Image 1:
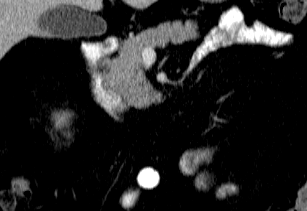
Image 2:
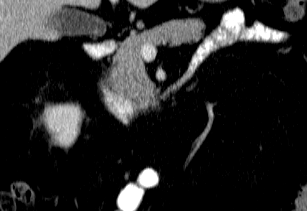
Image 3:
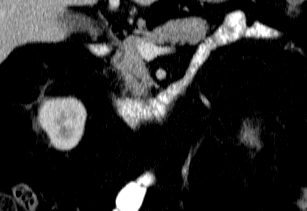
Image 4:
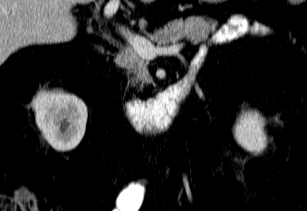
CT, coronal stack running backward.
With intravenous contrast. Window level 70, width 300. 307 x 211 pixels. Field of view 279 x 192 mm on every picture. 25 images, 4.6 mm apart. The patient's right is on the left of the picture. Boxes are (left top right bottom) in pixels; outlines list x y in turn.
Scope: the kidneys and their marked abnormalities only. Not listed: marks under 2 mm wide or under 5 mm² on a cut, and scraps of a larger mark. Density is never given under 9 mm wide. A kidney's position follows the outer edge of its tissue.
Right kidney: first seen on image 1. The left kidney comes into view on image 3. Image 3: right kidney (36 95 89 153) and left kidney (241 128 258 145). 9 x 8 mm focal lesion of the right kidney, on images 3 to 4, widest on image 4 at (58 123 70 134).
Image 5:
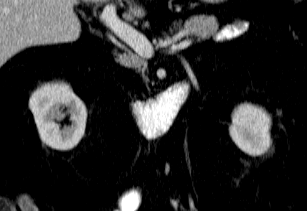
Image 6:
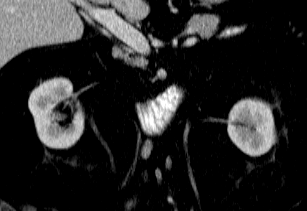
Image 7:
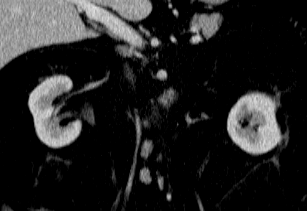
On image 7, right kidney (26 72 84 150) and left kidney (225 90 283 157).
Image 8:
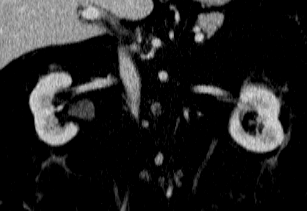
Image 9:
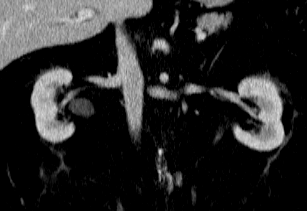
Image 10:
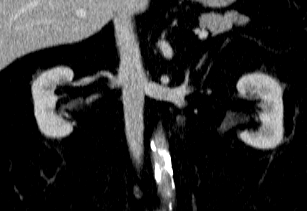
Image 8: right kidney (27 70 79 148) and left kidney (227 82 286 155). No focal lesion is marked on images 8 to 10.
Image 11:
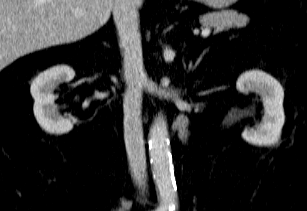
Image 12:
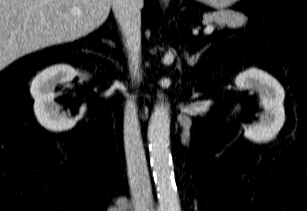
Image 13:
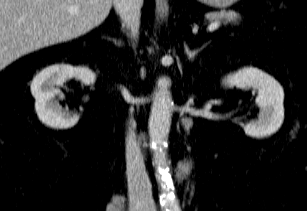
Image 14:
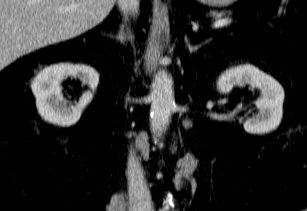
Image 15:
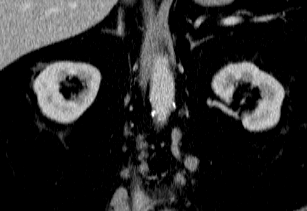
Image 11: right kidney (28 62 77 137) and left kidney (235 67 287 149). Images 11 to 15: no focal lesion recorded.
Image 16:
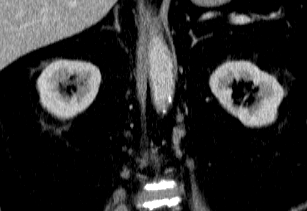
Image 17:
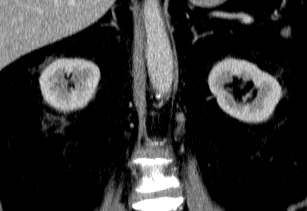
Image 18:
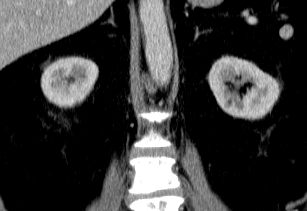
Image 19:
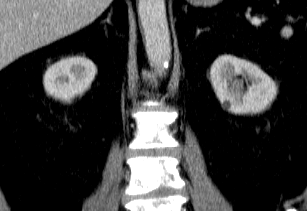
Image 18: right kidney (38 54 100 110) and left kidney (206 53 282 122). The left kidney has a focal lesion of 8 x 8 mm, seen from image 18 to 19; on image 19 it is at (221 99 232 110).
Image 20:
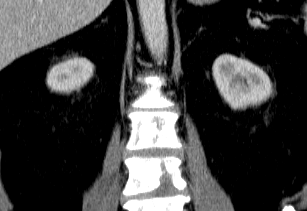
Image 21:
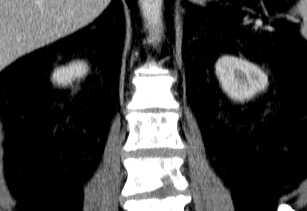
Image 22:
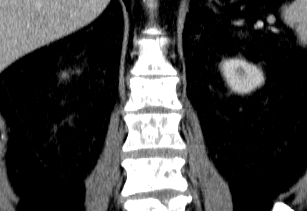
Image 21: right kidney (49 57 92 88) and left kidney (213 53 271 104). 10 x 8 mm focal lesion of the right kidney, seen from image 20 to 21; on image 21 it is at (70 83 82 96). Right kidney: last seen on image 21.
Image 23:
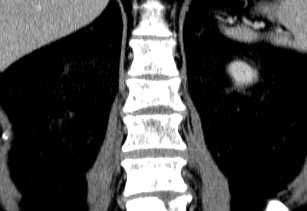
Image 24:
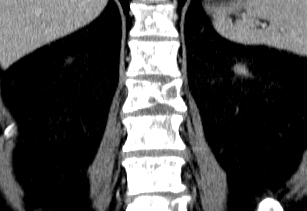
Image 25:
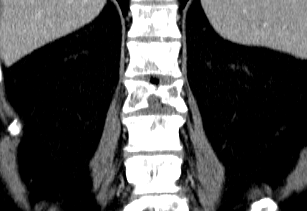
Image 23: left kidney (225 58 258 88). No focal lesion is marked on images 23 to 25. Left kidney: last seen on image 23.
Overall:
The right kidney has about 160 mL of tissue and two marked focal lesions.
Left kidney: about 160 mL of kidney tissue, one marked focal lesion.